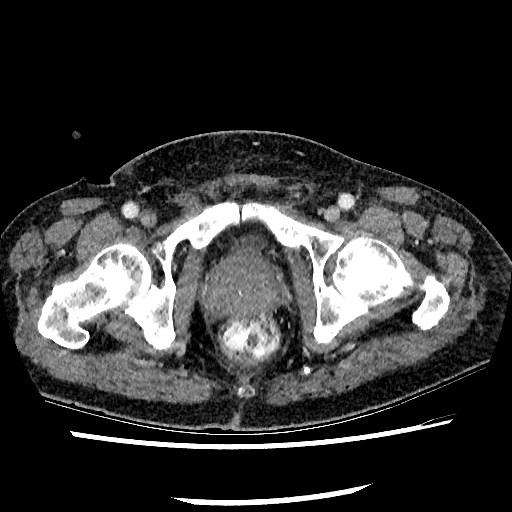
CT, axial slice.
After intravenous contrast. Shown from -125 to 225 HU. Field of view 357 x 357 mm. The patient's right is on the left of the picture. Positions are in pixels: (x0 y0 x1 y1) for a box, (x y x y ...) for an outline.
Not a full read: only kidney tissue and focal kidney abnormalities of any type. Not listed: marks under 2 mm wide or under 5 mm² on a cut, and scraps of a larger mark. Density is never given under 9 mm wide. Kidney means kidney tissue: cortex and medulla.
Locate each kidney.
The slice lies below the level of the kidneys, by about 12 cm; no kidney tissue is cut.
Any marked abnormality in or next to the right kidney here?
No.
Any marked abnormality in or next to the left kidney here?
No.